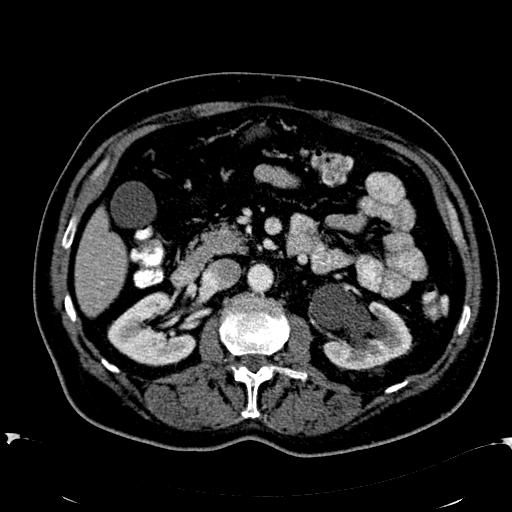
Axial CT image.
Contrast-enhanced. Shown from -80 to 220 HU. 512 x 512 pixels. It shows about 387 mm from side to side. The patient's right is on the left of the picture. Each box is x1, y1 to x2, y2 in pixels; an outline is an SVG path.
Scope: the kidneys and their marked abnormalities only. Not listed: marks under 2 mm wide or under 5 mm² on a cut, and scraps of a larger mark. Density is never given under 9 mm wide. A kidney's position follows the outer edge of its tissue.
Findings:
The right renal parenchyma is at x1=106 y1=291 x2=197 y2=367, cut through its interpolar region. The left renal parenchyma is at x1=322 y1=301 x2=413 y2=371; the slice crosses its interpolar region.
No focal abnormality is marked in either kidney on this image.